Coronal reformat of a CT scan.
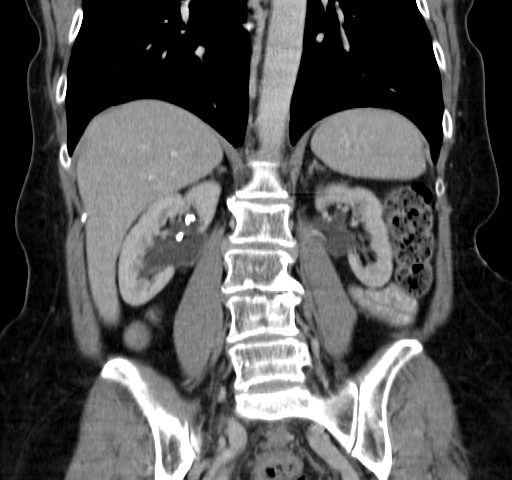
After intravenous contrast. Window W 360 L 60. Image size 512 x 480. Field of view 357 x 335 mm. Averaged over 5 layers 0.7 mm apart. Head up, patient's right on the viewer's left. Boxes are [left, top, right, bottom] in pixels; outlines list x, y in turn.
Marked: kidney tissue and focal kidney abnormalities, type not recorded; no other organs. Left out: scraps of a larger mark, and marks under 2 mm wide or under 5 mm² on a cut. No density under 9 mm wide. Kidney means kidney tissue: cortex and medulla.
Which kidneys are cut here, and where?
The right renal parenchyma is at [117, 179, 222, 309]. Left kidney tissue: [315, 182, 395, 292].
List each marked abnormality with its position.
No focal lesion is recorded in either kidney on this cut.